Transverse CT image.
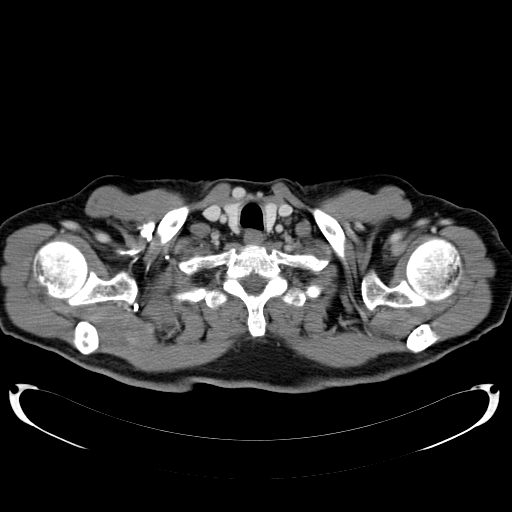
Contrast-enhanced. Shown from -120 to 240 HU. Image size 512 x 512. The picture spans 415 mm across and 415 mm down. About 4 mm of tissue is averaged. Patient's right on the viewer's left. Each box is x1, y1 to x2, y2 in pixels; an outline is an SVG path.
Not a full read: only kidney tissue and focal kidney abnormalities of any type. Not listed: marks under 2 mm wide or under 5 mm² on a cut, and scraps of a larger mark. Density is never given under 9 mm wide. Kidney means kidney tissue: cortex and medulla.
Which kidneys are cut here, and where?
This slice is roughly 25 cm above the level of the kidneys and shows no kidney.
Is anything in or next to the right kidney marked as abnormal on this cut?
No.
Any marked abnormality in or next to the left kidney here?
No.